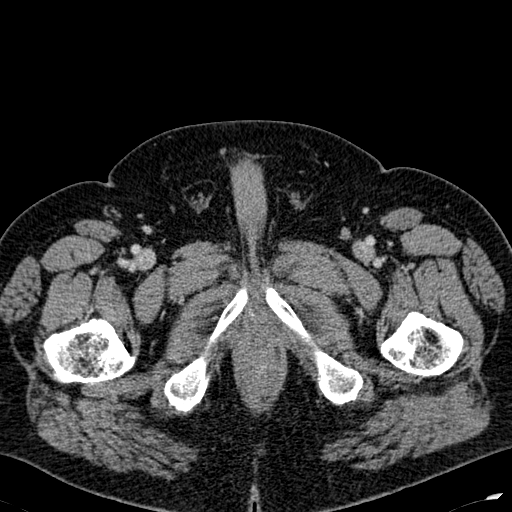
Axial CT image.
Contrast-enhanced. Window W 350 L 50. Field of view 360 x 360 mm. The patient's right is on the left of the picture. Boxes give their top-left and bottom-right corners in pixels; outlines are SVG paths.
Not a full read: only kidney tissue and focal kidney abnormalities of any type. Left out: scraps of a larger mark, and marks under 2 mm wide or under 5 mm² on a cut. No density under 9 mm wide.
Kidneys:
The slice lies below the level of the kidneys, by roughly 24 cm; no kidney tissue is cut.